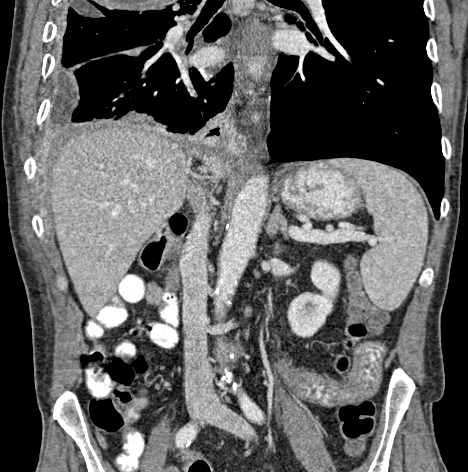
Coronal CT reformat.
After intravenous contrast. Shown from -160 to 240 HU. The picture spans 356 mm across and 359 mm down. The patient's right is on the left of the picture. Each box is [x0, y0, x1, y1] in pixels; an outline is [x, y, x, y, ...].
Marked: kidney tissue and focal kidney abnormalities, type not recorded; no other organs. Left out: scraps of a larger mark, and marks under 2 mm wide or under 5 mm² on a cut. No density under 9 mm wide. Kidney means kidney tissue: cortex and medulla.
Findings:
The right kidney is not seen on this cut. Left kidney tissue: outline [316, 262, 324, 262, 334, 267, 339, 274, 339, 285, 334, 297, 331, 300, 332, 305, 330, 313, 322, 326, 309, 337, 299, 337, 292, 330, 288, 319, 288, 310, 297, 296, 305, 292, 313, 292, 318, 295, 322, 293, 322, 292, 312, 282, 312, 268].
No focal abnormality is marked in the left kidney on this image.